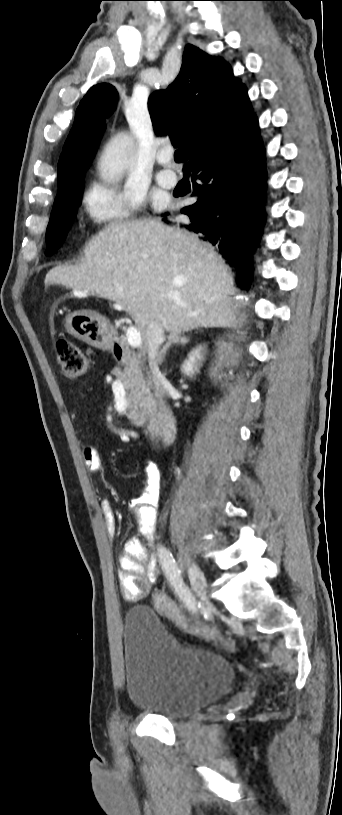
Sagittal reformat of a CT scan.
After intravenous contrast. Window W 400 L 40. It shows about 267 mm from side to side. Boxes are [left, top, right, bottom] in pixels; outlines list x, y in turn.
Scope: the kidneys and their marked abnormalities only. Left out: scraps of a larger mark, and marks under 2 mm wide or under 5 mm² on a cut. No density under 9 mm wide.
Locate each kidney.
Right kidney tissue: [179, 343, 207, 379].
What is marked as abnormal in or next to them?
The right kidney shows no marked focal lesion here.